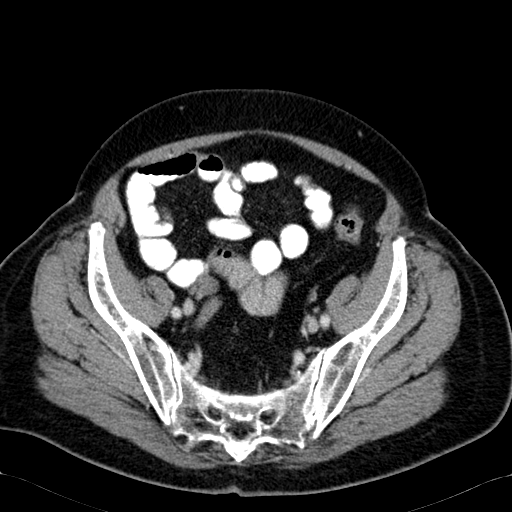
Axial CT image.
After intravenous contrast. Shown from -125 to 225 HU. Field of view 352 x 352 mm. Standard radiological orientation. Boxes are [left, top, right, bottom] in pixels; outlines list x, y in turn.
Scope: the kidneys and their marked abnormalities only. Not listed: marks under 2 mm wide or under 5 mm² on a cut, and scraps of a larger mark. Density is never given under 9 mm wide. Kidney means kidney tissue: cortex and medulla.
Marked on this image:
This slice is roughly 9 cm below the level of the kidney and shows no kidney.